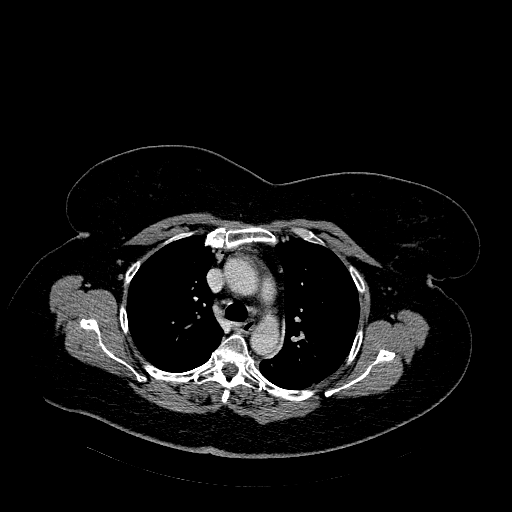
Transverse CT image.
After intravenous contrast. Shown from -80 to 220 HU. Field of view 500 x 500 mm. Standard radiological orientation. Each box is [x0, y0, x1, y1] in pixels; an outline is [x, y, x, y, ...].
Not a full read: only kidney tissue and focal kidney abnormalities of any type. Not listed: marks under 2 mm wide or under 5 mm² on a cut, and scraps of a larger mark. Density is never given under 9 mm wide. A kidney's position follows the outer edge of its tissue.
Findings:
This slice is about 18 cm above the level of the kidneys and shows no kidney.